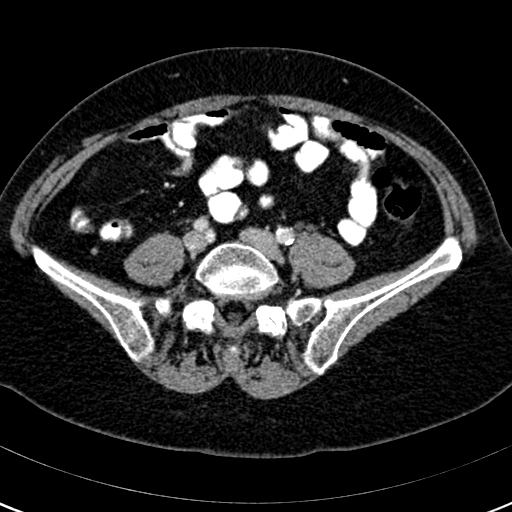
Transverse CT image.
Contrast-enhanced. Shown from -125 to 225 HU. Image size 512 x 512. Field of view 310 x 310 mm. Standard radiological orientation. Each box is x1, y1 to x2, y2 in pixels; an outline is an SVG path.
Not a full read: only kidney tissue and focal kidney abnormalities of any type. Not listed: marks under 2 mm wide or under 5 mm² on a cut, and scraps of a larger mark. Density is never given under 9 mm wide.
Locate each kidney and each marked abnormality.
No kidney is on this slice, which lies about 8 cm below the level of the kidneys.